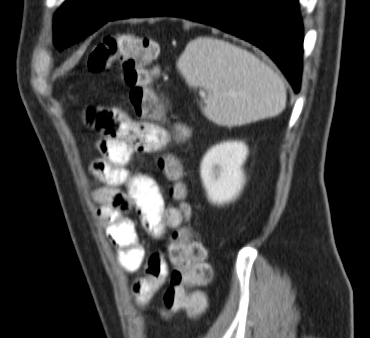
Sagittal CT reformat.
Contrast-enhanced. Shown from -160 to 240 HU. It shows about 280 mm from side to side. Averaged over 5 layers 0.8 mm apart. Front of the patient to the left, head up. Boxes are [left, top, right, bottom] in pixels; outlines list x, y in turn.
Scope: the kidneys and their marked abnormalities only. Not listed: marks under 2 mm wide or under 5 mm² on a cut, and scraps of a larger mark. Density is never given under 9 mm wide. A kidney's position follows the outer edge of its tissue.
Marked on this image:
Left kidney tissue: [198, 138, 250, 208].